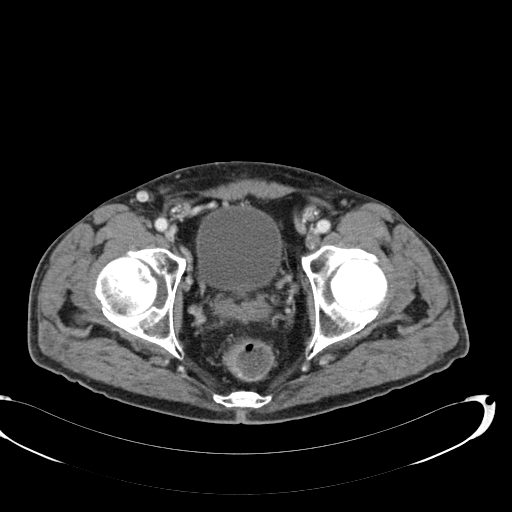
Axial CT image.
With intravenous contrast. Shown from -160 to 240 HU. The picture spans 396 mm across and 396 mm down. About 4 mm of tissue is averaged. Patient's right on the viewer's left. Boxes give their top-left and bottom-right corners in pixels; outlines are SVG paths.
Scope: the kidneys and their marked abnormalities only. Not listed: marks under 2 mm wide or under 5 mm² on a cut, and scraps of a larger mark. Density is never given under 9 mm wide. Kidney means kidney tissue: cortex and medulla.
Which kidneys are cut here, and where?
This slice is about 15 cm below the level of the kidney and shows no kidney.
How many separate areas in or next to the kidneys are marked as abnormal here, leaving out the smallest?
None.